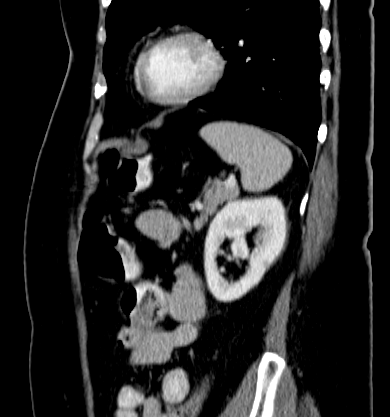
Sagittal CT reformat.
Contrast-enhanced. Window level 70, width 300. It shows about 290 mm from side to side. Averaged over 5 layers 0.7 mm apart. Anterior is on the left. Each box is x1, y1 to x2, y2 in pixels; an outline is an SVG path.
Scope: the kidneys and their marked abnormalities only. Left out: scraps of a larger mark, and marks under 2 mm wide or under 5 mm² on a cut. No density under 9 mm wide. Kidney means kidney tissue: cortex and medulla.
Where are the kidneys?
Left kidney tissue: outline M261 197H276L281 201L286 209V217L289 225V237L285 245L283 254L270 268L266 269L263 276L257 284L243 296L231 302H220L211 293L207 285L205 275V246L206 237L210 226L222 208L229 203L235 200L258 199Z.
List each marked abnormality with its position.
None to list on this cut.